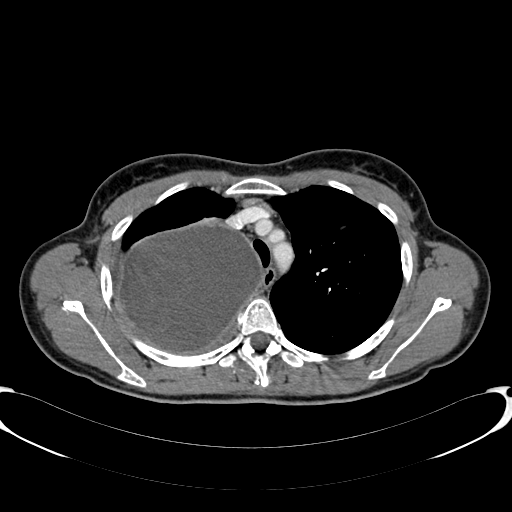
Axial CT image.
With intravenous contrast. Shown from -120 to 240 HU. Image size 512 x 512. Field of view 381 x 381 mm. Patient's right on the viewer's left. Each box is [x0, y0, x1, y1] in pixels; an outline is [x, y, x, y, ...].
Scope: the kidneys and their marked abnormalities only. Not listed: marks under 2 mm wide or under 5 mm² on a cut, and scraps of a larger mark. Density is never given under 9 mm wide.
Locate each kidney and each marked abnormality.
The slice lies above the level of the kidneys, by roughly 19 cm; no kidney tissue is cut.